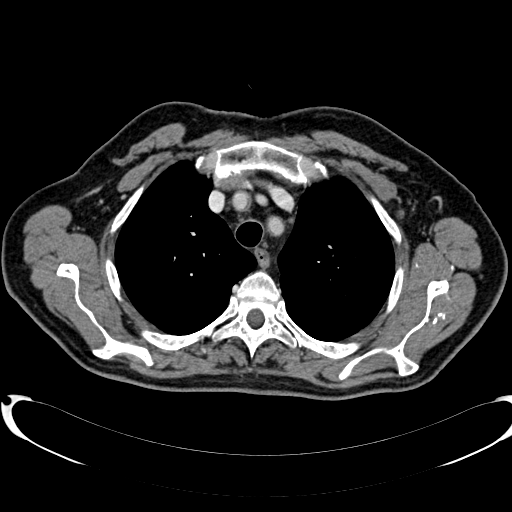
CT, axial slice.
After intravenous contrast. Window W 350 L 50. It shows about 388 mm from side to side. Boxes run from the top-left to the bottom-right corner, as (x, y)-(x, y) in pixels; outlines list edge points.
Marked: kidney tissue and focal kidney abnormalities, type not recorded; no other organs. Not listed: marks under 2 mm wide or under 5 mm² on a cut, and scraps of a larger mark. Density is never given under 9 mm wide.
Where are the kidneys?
The slice lies above the level of the kidneys, by roughly 24 cm; no kidney tissue is cut.
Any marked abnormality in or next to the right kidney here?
No.
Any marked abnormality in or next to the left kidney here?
No.